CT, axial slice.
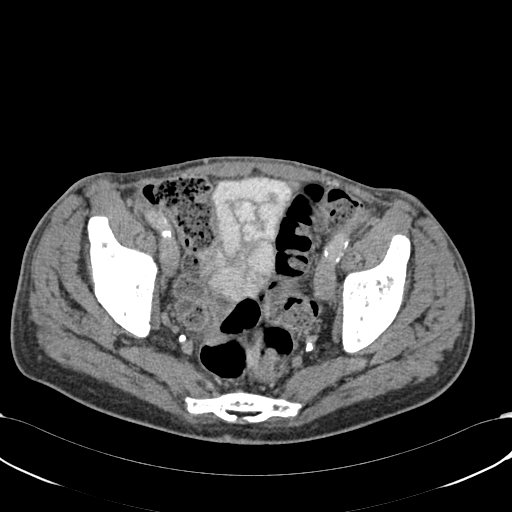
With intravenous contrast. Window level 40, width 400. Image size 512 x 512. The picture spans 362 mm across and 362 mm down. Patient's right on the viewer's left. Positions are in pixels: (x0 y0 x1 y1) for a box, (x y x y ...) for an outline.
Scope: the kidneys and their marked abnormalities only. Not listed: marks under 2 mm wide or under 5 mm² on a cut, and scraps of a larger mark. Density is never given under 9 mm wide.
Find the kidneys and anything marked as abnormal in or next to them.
No kidney is on this slice, which lies roughly 12 cm below the level of the kidneys.